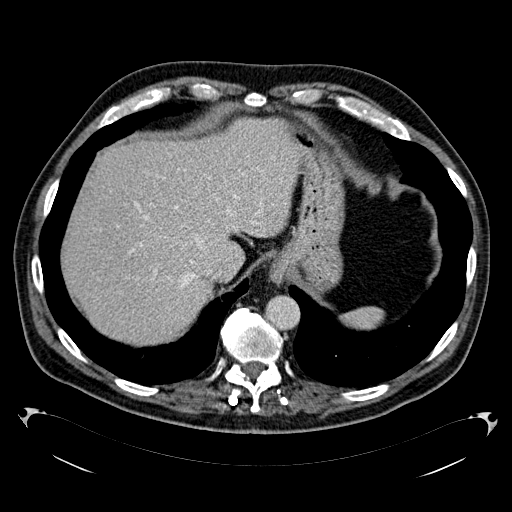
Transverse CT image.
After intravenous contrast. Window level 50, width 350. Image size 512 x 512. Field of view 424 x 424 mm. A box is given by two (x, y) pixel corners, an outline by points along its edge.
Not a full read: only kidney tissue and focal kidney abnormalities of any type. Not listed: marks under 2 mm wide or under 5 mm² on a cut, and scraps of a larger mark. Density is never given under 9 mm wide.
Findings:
No kidney is on this slice, which lies about 5 cm above the level of the kidney.